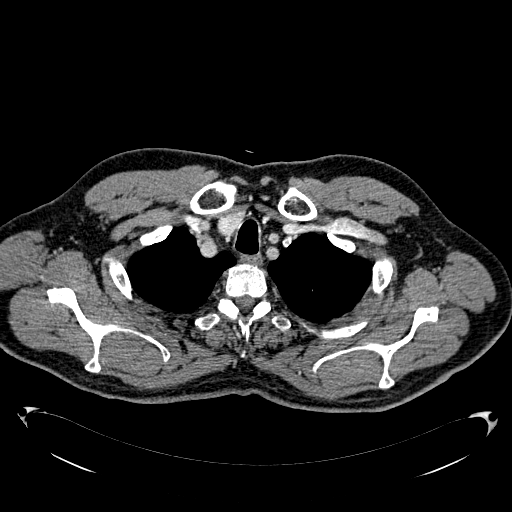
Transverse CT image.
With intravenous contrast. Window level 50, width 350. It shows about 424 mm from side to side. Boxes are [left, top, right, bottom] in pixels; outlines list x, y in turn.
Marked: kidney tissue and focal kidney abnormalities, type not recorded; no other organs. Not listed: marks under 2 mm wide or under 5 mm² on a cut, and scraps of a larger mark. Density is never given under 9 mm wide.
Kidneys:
No kidney is on this slice, which lies about 25 cm above the level of the kidney.